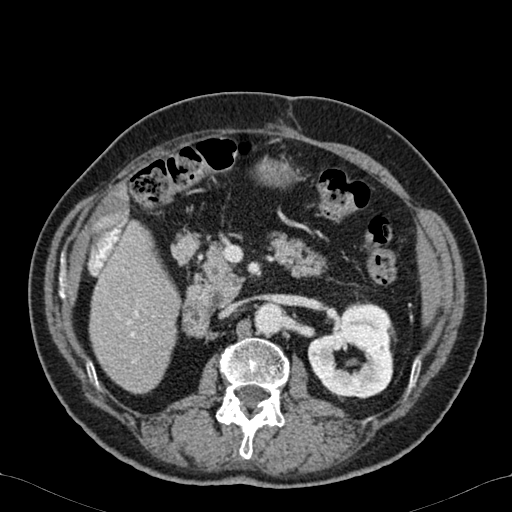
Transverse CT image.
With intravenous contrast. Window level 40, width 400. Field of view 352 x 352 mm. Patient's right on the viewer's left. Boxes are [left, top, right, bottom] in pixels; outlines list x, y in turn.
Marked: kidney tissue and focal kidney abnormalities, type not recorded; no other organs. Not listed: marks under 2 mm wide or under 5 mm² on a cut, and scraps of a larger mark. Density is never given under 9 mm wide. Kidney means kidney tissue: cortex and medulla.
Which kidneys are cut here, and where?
The right kidney is absent. Left kidney [306, 301, 394, 400].
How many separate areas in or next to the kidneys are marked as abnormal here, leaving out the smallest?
Two.
- Left renal abnormality, at [311, 350, 319, 358]; smaller than 5 mm in this plane.
- Left renal abnormality, at [379, 345, 385, 351]; smaller than 5 mm in this plane.